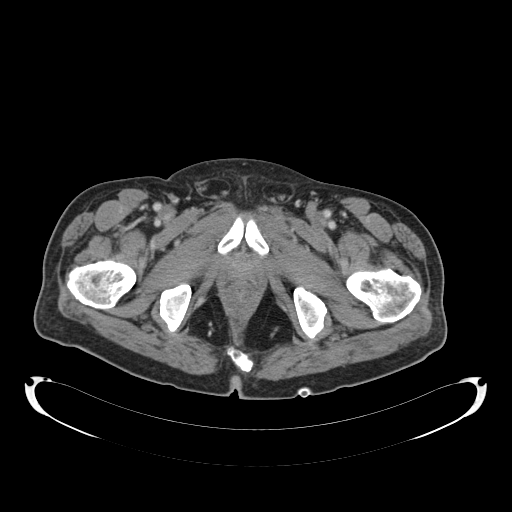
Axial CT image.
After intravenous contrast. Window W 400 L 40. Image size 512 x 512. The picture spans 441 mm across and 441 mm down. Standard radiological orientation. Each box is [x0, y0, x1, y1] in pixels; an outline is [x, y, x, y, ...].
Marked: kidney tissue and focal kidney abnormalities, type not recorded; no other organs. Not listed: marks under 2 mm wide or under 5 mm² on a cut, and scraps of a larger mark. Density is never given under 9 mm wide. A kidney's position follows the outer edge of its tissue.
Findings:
This slice is roughly 15 cm below the level of the kidneys and shows no kidney.